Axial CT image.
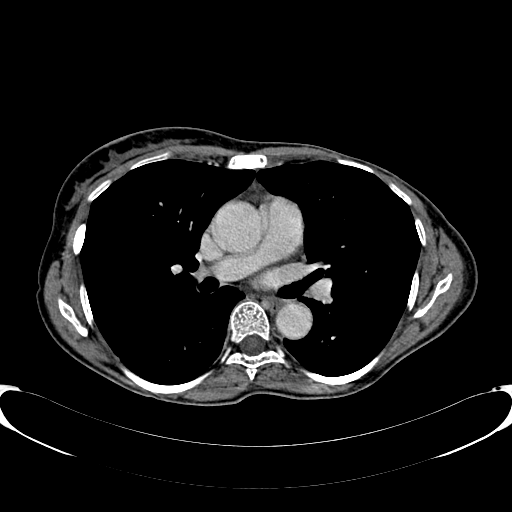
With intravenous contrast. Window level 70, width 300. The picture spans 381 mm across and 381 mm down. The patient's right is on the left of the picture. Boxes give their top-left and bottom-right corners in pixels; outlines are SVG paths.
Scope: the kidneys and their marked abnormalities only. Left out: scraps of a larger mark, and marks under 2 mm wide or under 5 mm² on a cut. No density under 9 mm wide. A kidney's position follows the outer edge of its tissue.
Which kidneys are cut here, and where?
No kidney is on this slice, which lies roughly 13 cm above the level of the kidneys.
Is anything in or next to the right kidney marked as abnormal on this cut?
No.
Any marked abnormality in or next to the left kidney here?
No.